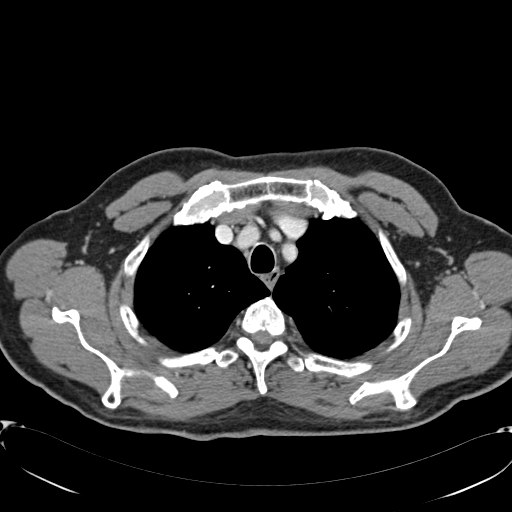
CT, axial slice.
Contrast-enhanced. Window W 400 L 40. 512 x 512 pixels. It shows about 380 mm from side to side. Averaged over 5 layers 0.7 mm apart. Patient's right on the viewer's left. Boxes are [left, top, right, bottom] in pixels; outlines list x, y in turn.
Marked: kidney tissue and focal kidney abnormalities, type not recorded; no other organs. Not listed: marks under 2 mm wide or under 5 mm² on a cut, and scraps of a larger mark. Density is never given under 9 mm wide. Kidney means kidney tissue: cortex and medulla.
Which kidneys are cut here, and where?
No kidney is on this slice, which lies roughly 22 cm above the level of the kidney.
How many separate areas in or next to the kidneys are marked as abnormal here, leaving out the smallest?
None.